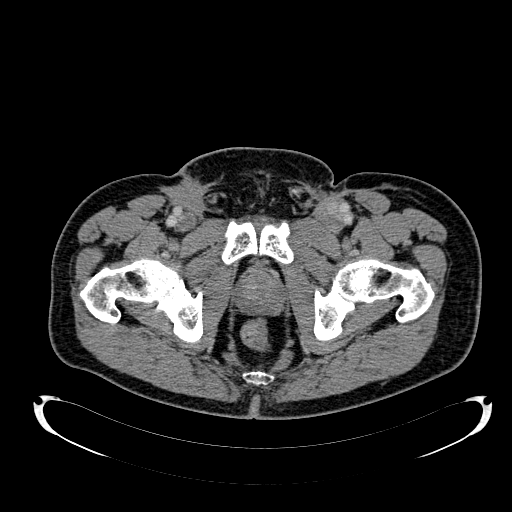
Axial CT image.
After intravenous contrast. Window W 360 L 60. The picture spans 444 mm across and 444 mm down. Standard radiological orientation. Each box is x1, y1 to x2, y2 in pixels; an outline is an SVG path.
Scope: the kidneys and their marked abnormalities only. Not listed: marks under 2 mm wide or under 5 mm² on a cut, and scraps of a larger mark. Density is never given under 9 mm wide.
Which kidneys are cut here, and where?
The slice lies below the level of the kidneys, by about 19 cm; no kidney tissue is cut.
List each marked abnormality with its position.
None.